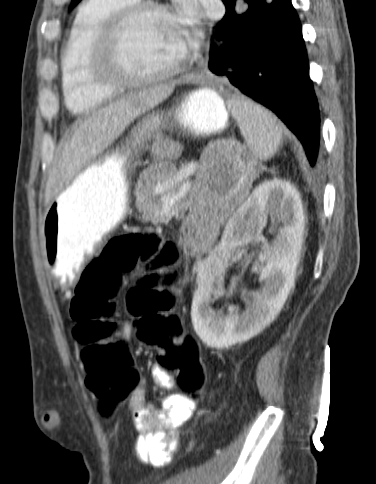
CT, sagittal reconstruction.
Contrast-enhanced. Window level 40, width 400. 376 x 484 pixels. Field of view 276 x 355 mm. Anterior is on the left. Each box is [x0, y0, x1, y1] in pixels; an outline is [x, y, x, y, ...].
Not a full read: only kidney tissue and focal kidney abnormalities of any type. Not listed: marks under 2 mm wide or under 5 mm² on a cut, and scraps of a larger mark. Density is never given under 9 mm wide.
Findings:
Left kidney tissue: [189, 178, 306, 351].
No focal abnormality is marked in the left kidney on this image.